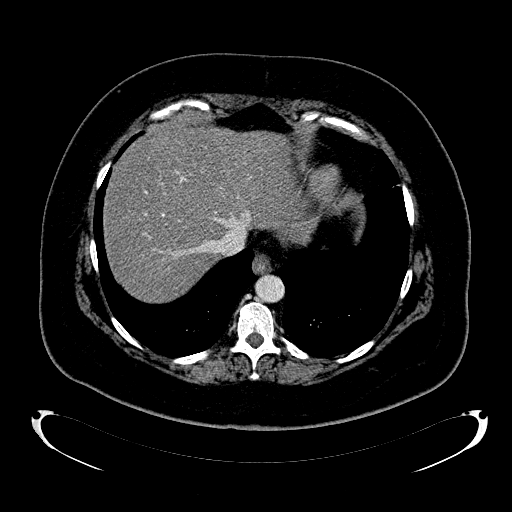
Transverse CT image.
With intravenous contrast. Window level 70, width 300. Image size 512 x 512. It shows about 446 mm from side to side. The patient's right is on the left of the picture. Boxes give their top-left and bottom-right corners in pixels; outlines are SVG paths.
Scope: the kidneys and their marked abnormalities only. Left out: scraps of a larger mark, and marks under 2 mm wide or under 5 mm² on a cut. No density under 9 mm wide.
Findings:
No kidney is on this slice, which lies roughly 6 cm above the level of the kidneys.